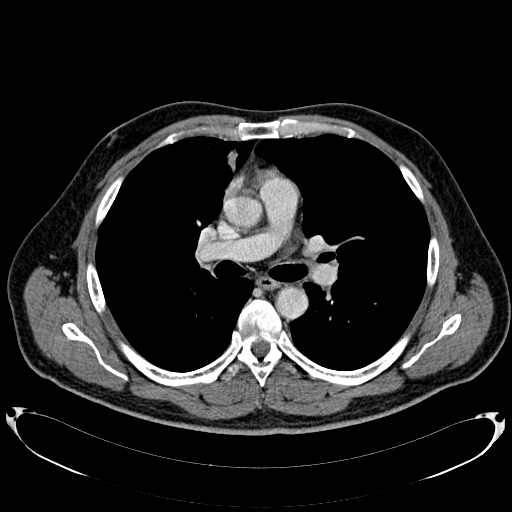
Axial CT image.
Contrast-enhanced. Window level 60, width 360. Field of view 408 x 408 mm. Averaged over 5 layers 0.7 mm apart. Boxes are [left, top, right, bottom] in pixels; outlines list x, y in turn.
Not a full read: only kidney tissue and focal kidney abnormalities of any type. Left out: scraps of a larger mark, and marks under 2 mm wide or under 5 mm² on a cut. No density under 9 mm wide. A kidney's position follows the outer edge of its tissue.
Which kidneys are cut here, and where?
The slice lies above the level of the kidneys, by roughly 18 cm; no kidney tissue is cut.
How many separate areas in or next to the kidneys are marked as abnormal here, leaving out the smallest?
None.